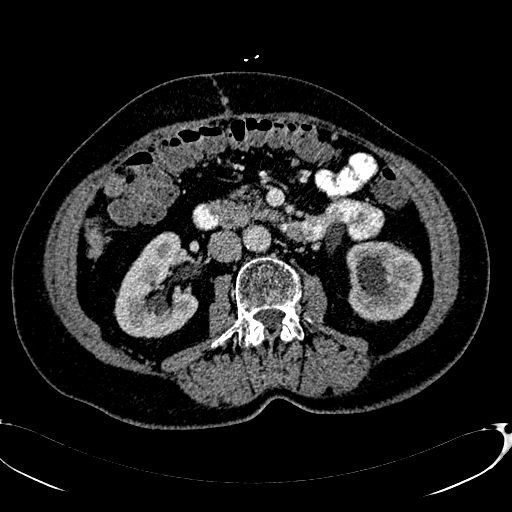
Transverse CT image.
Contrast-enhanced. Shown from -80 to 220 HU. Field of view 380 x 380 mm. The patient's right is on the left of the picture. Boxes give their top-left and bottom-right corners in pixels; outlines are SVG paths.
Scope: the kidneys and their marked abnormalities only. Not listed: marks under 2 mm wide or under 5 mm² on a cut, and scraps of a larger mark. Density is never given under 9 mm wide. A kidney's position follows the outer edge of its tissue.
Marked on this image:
Right kidney tissue: outline M164 233L175 234L179 238V250L159 282L149 289V292L145 298L147 301L145 312L148 315L161 314L172 305V298L175 295L181 294H187L189 296L195 297L198 301V308L185 324L169 335L135 337L127 333L119 323L115 312L117 297L120 292L124 278L133 267L136 260L140 258L146 247L156 236Z. Left kidney tissue: outline M369 242L393 243L400 248L404 253L417 258L420 264L422 265L423 284L415 297L414 305L404 316L391 320H373L365 318L360 314H357L356 310L350 304V295L352 292V280L349 272L348 274V253L352 249V247L354 250L355 249L354 247L359 243Z.
No focal abnormality is marked in either kidney on this image.